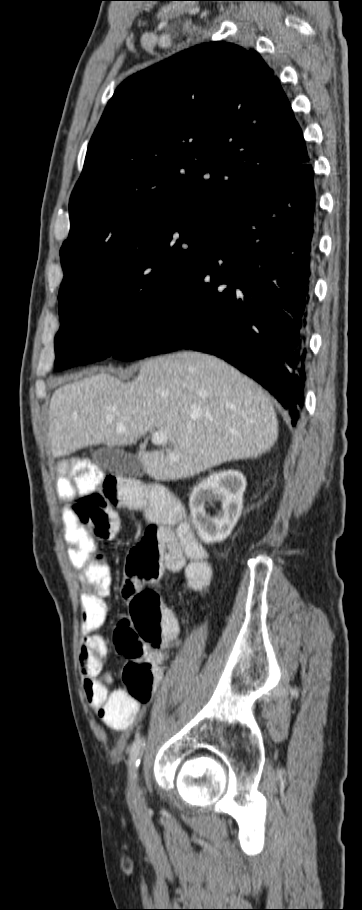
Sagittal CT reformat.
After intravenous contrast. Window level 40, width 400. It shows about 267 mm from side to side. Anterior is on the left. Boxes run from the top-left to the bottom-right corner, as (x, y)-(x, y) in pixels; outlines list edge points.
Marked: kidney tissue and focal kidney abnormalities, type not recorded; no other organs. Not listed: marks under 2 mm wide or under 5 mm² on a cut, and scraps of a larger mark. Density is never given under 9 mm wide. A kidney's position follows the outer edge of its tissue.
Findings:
Right kidney (187, 467)-(248, 545).
- Lesion of the right kidney, at (181, 515)-(192, 521); only its edge is cut here.